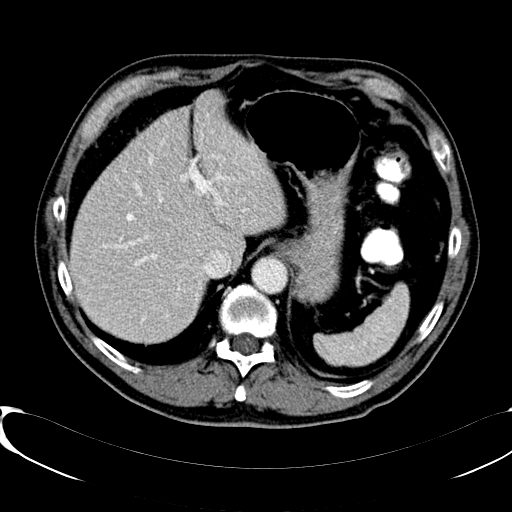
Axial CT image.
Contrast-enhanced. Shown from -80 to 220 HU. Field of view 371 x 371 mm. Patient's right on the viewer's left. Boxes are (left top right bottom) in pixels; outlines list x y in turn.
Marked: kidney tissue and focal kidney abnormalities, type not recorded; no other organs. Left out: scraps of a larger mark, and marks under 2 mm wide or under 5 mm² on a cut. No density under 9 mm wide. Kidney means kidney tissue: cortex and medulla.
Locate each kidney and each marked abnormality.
The slice lies above the level of the kidneys, by about 3 cm; no kidney tissue is cut.